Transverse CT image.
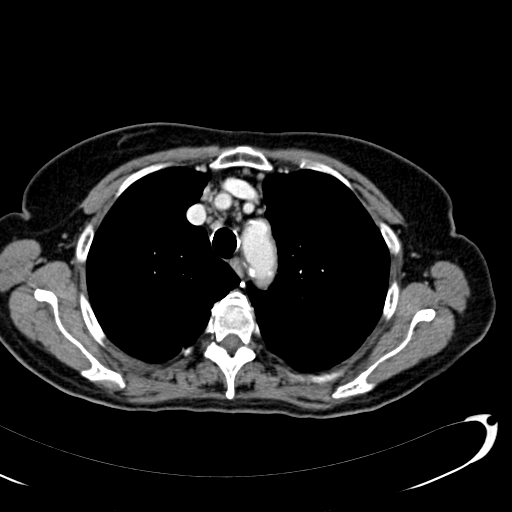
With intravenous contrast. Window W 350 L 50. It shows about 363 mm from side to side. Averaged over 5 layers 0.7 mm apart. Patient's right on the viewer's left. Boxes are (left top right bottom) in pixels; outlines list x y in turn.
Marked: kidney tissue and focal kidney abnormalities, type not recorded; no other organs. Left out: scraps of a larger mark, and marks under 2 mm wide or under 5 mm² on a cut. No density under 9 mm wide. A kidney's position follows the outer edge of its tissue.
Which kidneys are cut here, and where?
No kidney is on this slice, which lies about 21 cm above the level of the kidneys.
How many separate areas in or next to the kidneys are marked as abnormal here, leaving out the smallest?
None.